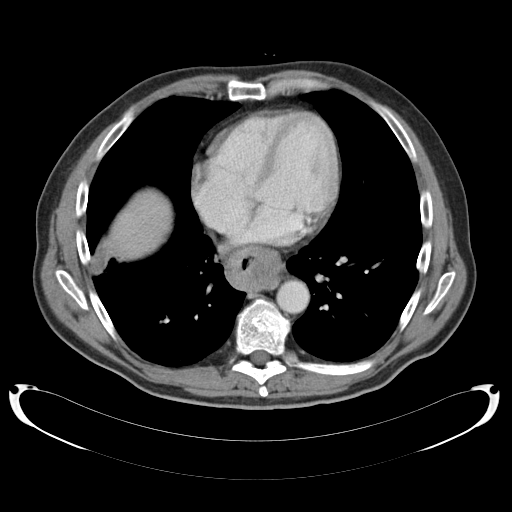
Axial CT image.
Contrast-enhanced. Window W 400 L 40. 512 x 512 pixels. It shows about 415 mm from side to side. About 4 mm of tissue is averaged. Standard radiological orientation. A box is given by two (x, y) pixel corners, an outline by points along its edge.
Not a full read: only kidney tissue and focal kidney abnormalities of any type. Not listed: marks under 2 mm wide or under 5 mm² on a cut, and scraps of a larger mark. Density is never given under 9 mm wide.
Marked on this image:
The slice lies above the level of the kidneys, by about 9 cm; no kidney tissue is cut.